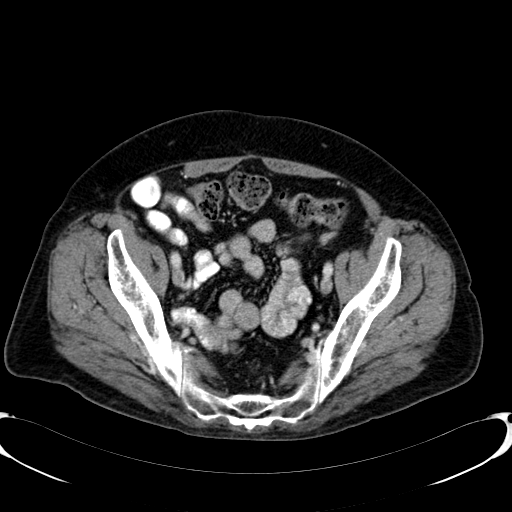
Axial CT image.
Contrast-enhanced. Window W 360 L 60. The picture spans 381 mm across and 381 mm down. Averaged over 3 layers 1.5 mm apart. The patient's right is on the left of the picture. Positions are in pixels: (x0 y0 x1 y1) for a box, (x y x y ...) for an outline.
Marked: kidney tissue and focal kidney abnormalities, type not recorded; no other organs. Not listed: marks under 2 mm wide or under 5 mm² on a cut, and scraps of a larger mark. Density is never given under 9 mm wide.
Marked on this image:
The slice lies below the level of the kidney, by about 8 cm; no kidney tissue is cut.